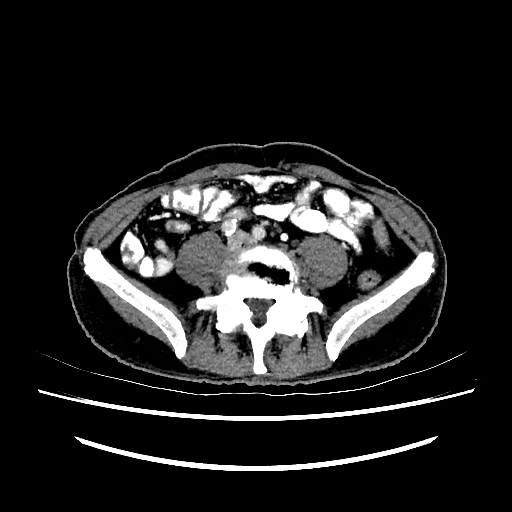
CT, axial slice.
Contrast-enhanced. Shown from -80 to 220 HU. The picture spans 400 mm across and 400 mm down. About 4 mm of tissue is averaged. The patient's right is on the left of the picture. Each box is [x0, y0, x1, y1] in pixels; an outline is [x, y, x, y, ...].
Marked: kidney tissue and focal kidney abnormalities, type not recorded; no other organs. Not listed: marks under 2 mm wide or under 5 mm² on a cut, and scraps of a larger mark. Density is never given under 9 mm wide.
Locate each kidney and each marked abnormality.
This slice is about 4 cm below the level of the kidneys and shows no kidney.